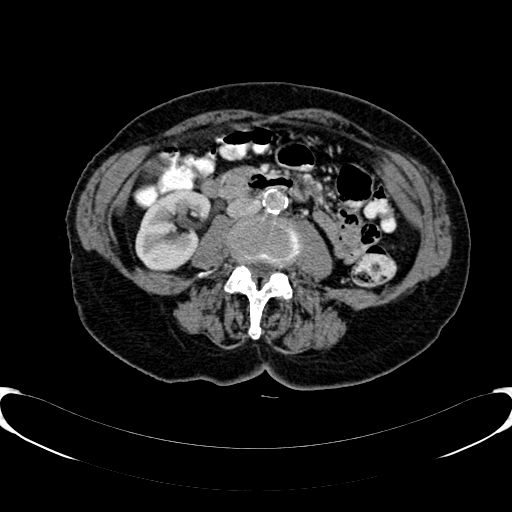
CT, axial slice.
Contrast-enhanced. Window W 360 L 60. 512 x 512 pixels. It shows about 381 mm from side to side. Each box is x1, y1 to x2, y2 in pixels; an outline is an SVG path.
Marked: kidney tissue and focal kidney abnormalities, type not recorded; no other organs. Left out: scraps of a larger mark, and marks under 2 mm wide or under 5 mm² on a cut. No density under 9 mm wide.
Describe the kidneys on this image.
The right renal parenchyma is at x1=133 y1=188 x2=212 y2=272, cut through its mid portion. No left kidney on this image.
No lesion is recorded in the right kidney on this cut.